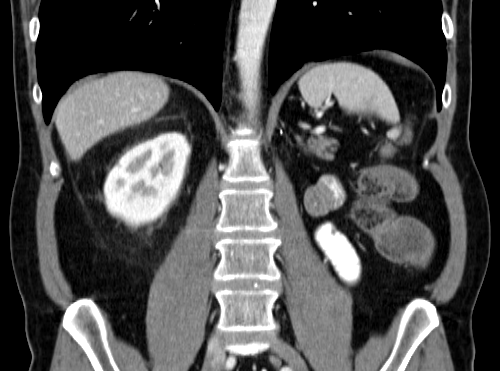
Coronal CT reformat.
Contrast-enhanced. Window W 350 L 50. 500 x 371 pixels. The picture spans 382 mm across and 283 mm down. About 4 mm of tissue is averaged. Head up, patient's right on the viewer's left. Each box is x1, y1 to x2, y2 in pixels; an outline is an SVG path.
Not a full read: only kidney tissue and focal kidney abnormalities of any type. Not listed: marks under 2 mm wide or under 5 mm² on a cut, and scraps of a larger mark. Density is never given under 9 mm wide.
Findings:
Right kidney x1=102 y1=130 x2=192 y2=229. No left kidney on this image.
Right renal lesion, at x1=113 y1=162 x2=121 y2=168; smaller than 5 mm in this plane.